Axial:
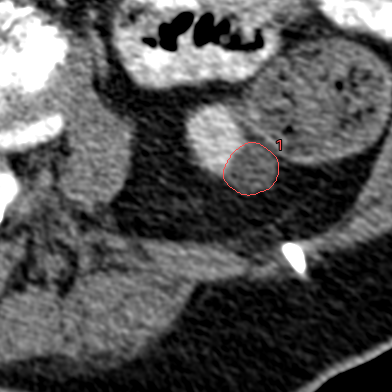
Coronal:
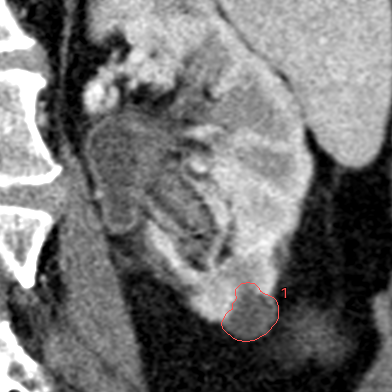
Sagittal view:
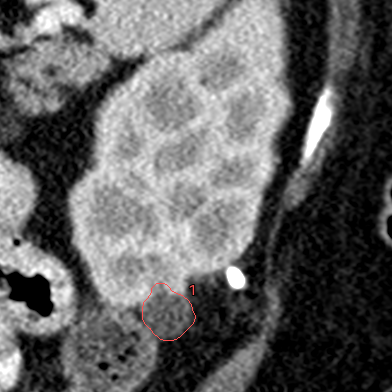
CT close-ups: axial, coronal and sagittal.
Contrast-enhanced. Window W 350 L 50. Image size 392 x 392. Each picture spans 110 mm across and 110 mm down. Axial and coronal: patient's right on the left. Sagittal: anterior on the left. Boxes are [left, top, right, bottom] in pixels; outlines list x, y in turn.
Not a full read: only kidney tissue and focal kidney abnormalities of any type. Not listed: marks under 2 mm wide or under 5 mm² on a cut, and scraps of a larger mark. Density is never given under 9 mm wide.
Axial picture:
Left kidney tissue: outline [207, 106, 230, 107, 241, 119, 244, 136, 248, 143, 232, 156, 224, 172, 211, 169, 204, 164, 189, 140, 188, 123, 191, 116]; the slice crosses its lower pole.
1. Focal lesion of the left kidney, posterolateral part, 15 mm, average density 5 HU, near water density.
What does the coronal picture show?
Left kidney tissue: outline [102, 0, 208, 0, 219, 17, 239, 34, 243, 46, 274, 75, 289, 93, 301, 114, 304, 141, 311, 157, 313, 172, 298, 223, 277, 262, 277, 275, 272, 294, 271, 296, 264, 296, 254, 286, 243, 285, 237, 292, 239, 298, 234, 311, 223, 322, 211, 319, 200, 309, 183, 273, 150, 245, 150, 237, 153, 234, 165, 233, 179, 240, 183, 247, 191, 252, 191, 261, 203, 264, 224, 249, 230, 241, 230, 230, 202, 210, 202, 201, 196, 188, 196, 183, 203, 179, 213, 168, 213, 145, 223, 132, 218, 126, 207, 120, 207, 111, 214, 102, 211, 89, 204, 82, 191, 83, 182, 74, 173, 72, 144, 50, 131, 46, 117, 32, 109, 33, 103, 37, 96, 36, 93, 30, 93, 15] (cut off by the picture's edge).
1. The left kidney has a focal lesion of 16 mm, lower pole.
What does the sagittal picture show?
Left kidney tissue: outline [238, 0, 286, 0, 284, 19, 286, 23, 286, 84, 289, 95, 289, 114, 278, 141, 276, 171, 267, 192, 255, 233, 235, 261, 197, 277, 189, 286, 187, 299, 171, 294, 163, 286, 159, 286, 144, 306, 115, 304, 96, 290, 76, 248, 69, 217, 69, 202, 73, 189, 93, 159, 94, 119, 97, 110, 110, 92, 120, 86, 139, 67, 156, 58, 188, 49, 203, 38, 222, 20].
1. 16 mm focal lesion of the left kidney, lower pole.
The focal lesion at [223, 142, 279, 196] (axial), [221, 282, 279, 342] (coronal) and [142, 283, 196, 341] (sagittal) is one and the same: left kidney, lower pole, 15 mm wide, 14 mm deep and 16 mm tall on these cuts.